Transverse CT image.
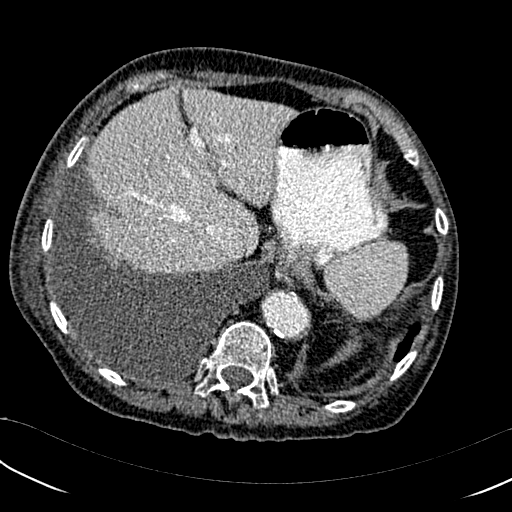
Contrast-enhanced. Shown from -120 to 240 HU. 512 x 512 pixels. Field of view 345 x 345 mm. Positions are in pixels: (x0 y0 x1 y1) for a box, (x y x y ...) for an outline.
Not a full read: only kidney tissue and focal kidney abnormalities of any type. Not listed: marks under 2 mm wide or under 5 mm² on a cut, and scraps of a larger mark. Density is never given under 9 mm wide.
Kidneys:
This slice is less than 3 cm above the level of the kidney and shows no kidney.